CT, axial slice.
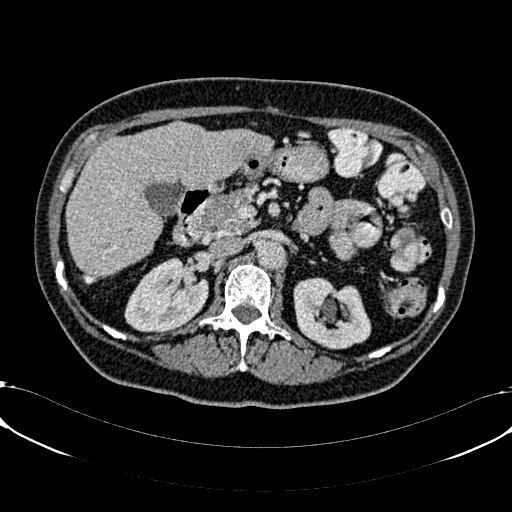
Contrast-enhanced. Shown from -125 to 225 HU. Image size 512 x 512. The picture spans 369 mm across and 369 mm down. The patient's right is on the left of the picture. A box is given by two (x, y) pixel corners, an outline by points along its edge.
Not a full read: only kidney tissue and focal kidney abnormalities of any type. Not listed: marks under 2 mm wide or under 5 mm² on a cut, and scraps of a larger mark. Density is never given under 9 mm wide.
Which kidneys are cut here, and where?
Right kidney tissue: outline (172, 259) (177, 259) (182, 263) (181, 276) (175, 289) (177, 290) (189, 288) (201, 280) (206, 280) (209, 289) (209, 295) (206, 303) (190, 321) (174, 330) (167, 332) (146, 332) (133, 328) (126, 321) (125, 318) (125, 310) (127, 308) (128, 302) (132, 294) (139, 282) (147, 274) (160, 264). Left kidney tissue: outline (314, 278) (325, 279) (333, 287) (316, 308) (314, 319) (328, 329) (334, 330) (349, 321) (351, 316) (348, 309) (339, 299) (337, 301) (336, 294) (337, 290) (339, 291) (346, 286) (353, 286) (357, 289) (360, 294) (368, 318) (372, 324) (371, 333) (365, 341) (346, 348) (330, 349) (310, 340) (301, 332) (297, 324) (293, 291) (294, 288) (302, 281).
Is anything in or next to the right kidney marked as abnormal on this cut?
None to list on this cut.
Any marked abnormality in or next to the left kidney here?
No. The left kidney shows no marked lesion here.